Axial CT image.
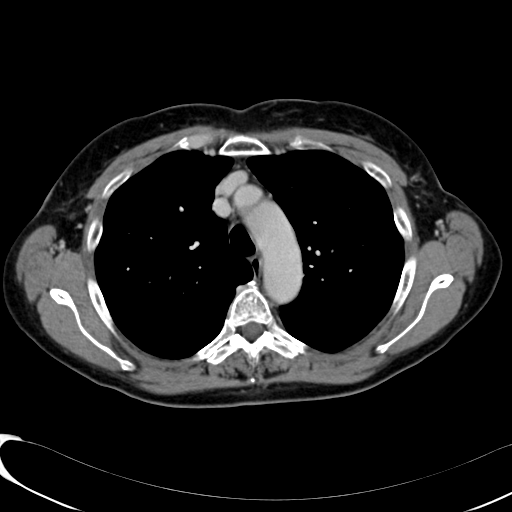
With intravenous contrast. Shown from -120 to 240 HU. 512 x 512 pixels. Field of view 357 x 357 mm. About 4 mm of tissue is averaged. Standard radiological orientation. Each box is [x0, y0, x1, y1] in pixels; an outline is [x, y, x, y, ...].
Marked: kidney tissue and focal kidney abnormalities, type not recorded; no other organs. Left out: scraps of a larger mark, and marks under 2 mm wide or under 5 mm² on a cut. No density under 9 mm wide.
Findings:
No kidney is on this slice, which lies about 19 cm above the level of the kidneys.